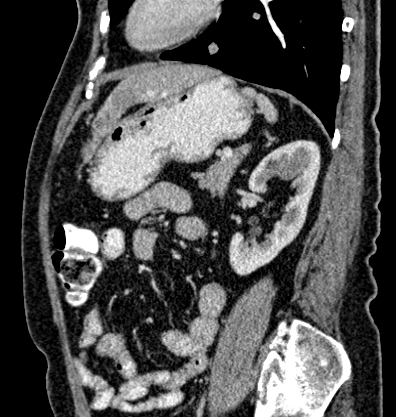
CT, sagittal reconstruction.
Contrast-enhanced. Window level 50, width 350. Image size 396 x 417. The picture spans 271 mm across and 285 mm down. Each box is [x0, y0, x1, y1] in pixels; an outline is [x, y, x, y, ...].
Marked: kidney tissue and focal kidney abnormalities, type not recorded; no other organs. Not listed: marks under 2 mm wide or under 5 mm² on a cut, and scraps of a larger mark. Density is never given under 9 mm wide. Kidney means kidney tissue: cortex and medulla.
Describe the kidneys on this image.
Left kidney tissue: [229, 137, 322, 277].
No focal abnormality is marked in the left kidney on this image.